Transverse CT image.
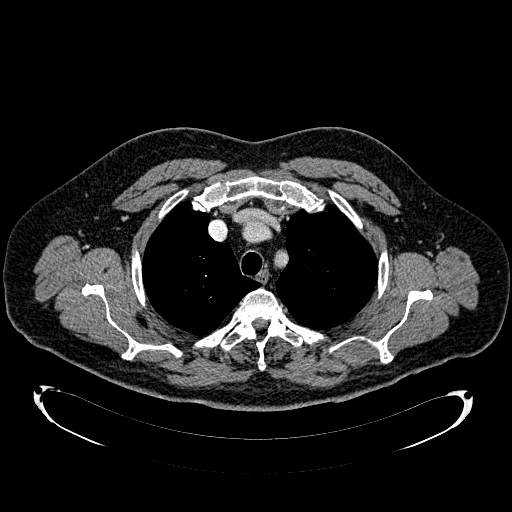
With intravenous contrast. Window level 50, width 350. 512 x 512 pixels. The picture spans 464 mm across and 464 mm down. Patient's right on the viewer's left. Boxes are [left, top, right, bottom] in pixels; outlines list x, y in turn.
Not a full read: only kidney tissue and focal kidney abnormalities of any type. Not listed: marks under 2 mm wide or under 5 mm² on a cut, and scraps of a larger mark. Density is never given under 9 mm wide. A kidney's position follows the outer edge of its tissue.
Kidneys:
The slice lies above the level of the kidneys, by about 24 cm; no kidney tissue is cut.